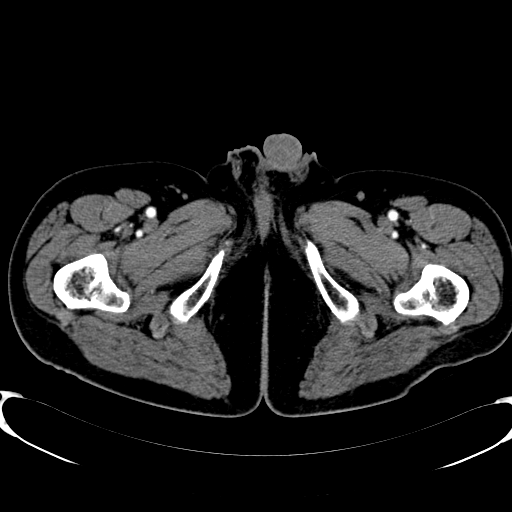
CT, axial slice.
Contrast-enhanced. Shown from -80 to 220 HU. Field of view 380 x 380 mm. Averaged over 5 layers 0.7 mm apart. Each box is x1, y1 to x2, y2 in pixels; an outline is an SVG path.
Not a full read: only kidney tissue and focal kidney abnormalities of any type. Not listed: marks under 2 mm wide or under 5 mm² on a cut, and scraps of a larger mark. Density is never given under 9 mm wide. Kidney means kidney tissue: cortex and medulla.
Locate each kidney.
The slice lies below the level of the kidneys, by about 26 cm; no kidney tissue is cut.
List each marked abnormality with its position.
None.